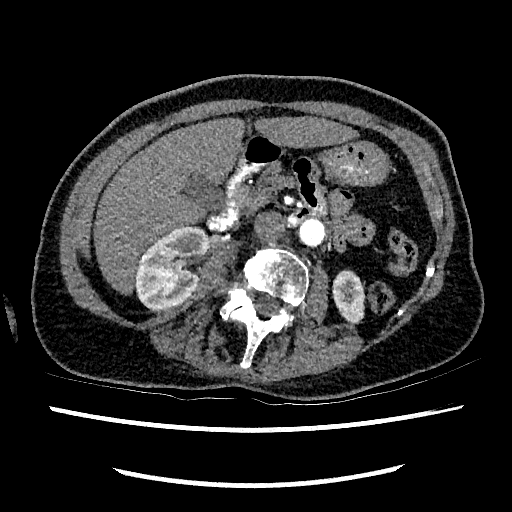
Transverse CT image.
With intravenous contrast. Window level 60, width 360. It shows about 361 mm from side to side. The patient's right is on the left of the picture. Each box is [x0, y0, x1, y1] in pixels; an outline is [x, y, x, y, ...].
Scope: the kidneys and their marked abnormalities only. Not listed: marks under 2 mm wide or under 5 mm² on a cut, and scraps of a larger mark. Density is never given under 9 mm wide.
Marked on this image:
Right kidney tissue: outline [183, 227, 198, 227, 206, 232, 209, 239, 209, 249, 206, 253, 198, 253, 187, 257, 178, 256, 175, 259, 176, 260, 183, 260, 183, 268, 198, 276, 198, 287, 188, 298, 173, 307, 164, 309, 148, 308, 140, 300, 136, 289, 136, 277, 141, 257, 155, 242, 171, 233, 173, 230]; the slice crosses its middle third. Left kidney tissue: outline [345, 272, 351, 272, 355, 274, 360, 280, 364, 290, 364, 316, 363, 319, 359, 322, 352, 322, 346, 319, 335, 301, 334, 283, 336, 277, 341, 273], cut through its lower third.
No focal abnormality is marked in either kidney on this image.